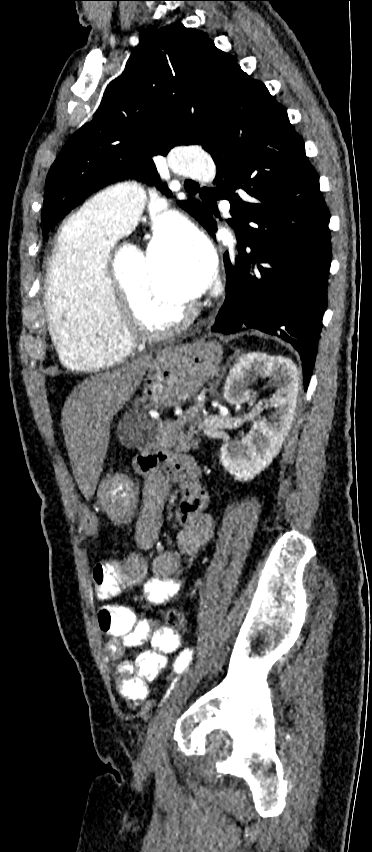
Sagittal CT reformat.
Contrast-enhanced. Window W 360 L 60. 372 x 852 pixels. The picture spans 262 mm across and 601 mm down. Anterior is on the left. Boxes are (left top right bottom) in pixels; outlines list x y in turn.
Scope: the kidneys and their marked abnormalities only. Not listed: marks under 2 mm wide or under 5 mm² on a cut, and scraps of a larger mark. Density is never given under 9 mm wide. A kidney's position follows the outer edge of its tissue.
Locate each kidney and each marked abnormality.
Left kidney tissue: outline (249 353 282 355 284 357 290 358 297 369 298 386 296 408 292 416 290 429 277 453 269 464 266 465 257 474 250 478 239 478 230 473 229 469 225 466 225 464 220 458 222 445 243 439 251 432 257 421 270 421 273 418 271 413 274 410 274 408 270 405 269 399 277 388 275 386 271 384 267 378 258 377 255 382 252 380 247 386 251 391 257 392 258 397 241 403 229 403 226 401 223 390 229 377 230 371 238 359).
The left kidney shows no marked focal abnormality here.